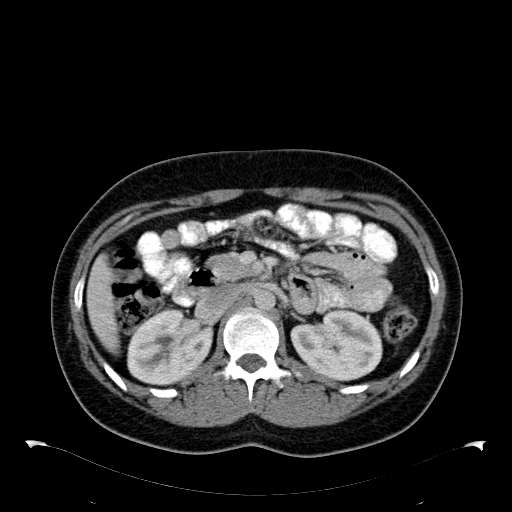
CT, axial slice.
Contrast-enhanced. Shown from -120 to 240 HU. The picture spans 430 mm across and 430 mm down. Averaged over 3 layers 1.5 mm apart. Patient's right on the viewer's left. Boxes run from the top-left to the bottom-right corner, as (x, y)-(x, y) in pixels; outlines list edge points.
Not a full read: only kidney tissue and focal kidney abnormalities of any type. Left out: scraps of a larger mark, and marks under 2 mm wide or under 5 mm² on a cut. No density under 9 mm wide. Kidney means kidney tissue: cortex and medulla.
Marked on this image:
Right kidney tissue: outline (171, 310) (179, 311) (183, 314) (184, 323) (186, 326) (202, 326) (211, 329) (212, 340) (209, 352) (197, 369) (191, 375) (181, 381) (168, 385) (156, 385) (139, 380) (131, 373) (128, 364) (128, 351) (132, 337) (137, 328) (147, 320) (163, 312), cut through its middle third. Left kidney tissue: outline (333, 311) (356, 313) (359, 316) (367, 319) (379, 333) (382, 345) (381, 360) (373, 371) (361, 377) (360, 379) (350, 381) (337, 381) (317, 373) (315, 370) (308, 367) (304, 361) (302, 361) (292, 343) (291, 332) (295, 326) (319, 326) (319, 324) (323, 322) (326, 314).
No focal abnormality is recorded in either kidney on this cut.